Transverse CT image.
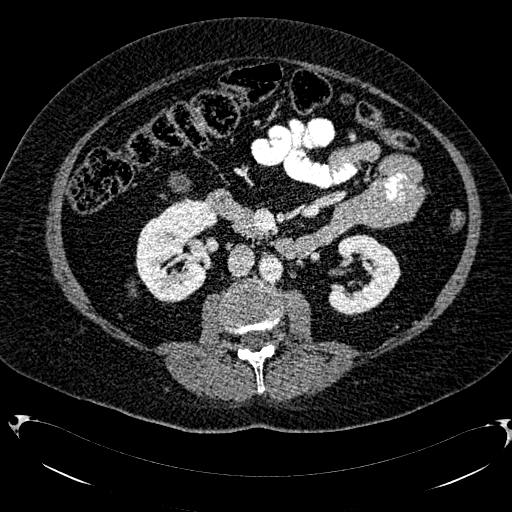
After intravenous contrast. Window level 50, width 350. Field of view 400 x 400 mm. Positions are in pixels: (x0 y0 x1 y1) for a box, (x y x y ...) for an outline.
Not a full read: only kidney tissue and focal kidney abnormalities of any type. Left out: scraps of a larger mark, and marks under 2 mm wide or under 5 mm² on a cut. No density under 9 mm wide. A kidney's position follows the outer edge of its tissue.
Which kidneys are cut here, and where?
Right kidney tissue: (136 200 217 304). Left kidney tissue: (328 233 402 316), at the level of its interpolar region.
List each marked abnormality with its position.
No focal abnormality is marked in either kidney on this image.